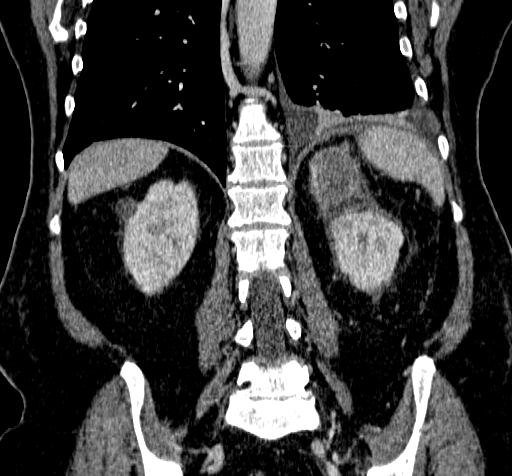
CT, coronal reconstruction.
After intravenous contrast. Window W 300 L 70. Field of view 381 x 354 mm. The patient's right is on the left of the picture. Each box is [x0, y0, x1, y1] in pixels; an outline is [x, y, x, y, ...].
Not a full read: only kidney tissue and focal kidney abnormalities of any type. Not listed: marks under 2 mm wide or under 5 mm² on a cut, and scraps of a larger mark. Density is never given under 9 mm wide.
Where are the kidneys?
Right kidney tissue: outline [164, 180, 173, 182, 174, 185, 178, 185, 185, 181, 191, 186, 195, 194, 196, 200, 198, 202, 199, 234, 196, 239, 195, 248, 192, 251, 191, 256, 171, 284, 163, 292, 155, 296, 148, 296, 138, 288, 137, 283, 133, 280, 133, 277, 125, 268, 122, 242, 124, 240, 126, 220, 138, 210, 136, 209, 137, 206, 145, 199, 146, 194, 151, 187, 157, 182]. Left kidney [329, 210, 406, 294].
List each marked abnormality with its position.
The right kidney has a focal abnormality of 16 x 15 mm, lateral upper third, outline [125, 198, 132, 198, 137, 207, 135, 209, 137, 212, 130, 218, 123, 218, 121, 216, 119, 216, 117, 212, 118, 202]; mean about 20 HU, hypodense to the adjacent parenchyma (125 HU).
Mass next to the left kidney, 46 x 38 mm, outline [329, 147, 342, 147, 345, 149, 356, 162, 362, 177, 352, 198, 346, 202, 341, 202, 338, 206, 323, 206, 320, 204, 315, 199, 312, 181, 312, 161, 314, 157, 323, 149, 327, 149]; more likely adrenal than renal; about 50 HU inside.